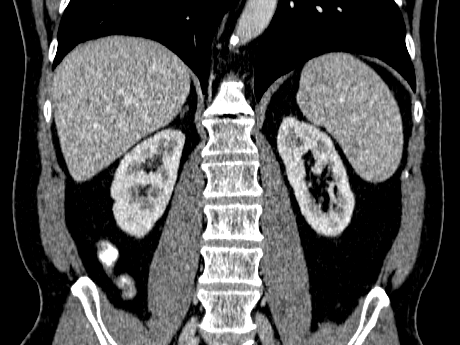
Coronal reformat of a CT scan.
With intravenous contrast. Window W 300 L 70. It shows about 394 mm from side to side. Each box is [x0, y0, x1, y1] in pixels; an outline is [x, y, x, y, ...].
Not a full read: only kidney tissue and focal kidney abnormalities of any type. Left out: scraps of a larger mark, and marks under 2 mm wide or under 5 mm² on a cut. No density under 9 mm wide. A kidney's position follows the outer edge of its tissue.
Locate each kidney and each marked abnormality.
Right kidney tissue: outline [167, 128, 175, 128, 185, 135, 185, 140, 182, 147, 181, 159, 177, 169, 177, 175, 175, 178, 171, 196, 166, 205, 167, 207, 159, 221, 154, 224, 144, 235, 138, 236, 134, 233, 130, 233, 123, 230, 114, 217, 112, 213, 113, 204, 116, 201, 112, 197, 111, 186, 124, 156, 140, 142, 152, 137]. Left kidney tissue: outline [286, 117, 291, 117, 298, 121, 303, 121, 305, 123, 310, 123, 315, 128, 318, 128, 324, 132, 336, 147, 341, 162, 345, 168, 347, 180, 353, 193, 353, 209, 349, 224, 339, 235, 335, 237, 329, 237, 315, 230, 299, 209, 297, 197, 294, 193, 295, 189, 292, 186, 290, 178, 285, 170, 284, 159, 279, 154, 277, 147, 277, 135, 279, 128, 283, 119].
No focal abnormality is marked in either kidney on this image.